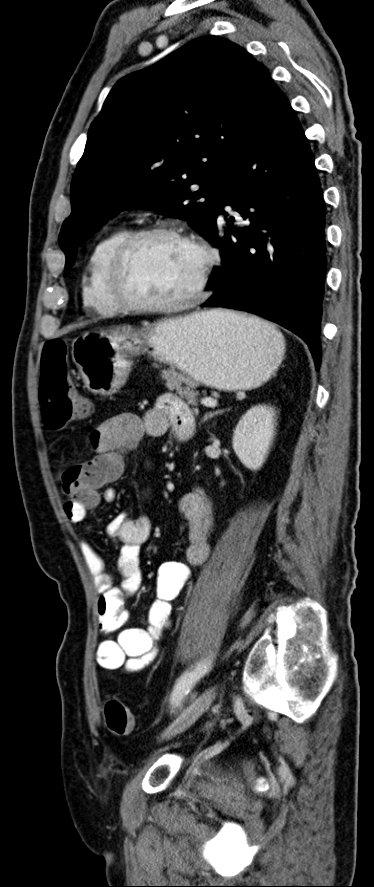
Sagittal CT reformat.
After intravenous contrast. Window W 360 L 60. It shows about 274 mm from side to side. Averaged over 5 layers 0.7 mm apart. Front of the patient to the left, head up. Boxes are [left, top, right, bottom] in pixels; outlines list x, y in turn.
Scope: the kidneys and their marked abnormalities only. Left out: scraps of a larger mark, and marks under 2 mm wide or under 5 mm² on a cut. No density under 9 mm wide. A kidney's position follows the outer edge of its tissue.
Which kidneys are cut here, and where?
The left renal parenchyma is at [230, 403, 279, 472].
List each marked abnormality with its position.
No abnormality is recorded in the left kidney on this cut.